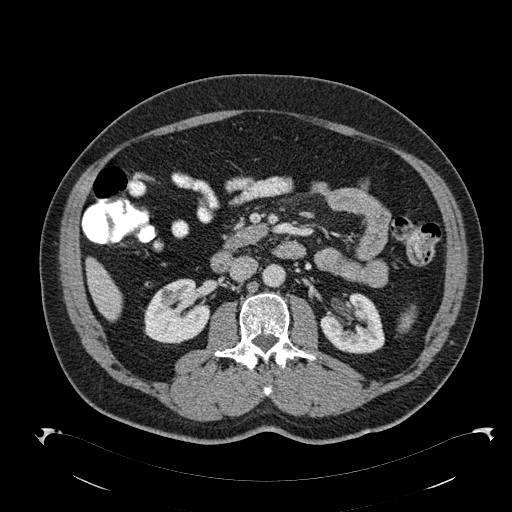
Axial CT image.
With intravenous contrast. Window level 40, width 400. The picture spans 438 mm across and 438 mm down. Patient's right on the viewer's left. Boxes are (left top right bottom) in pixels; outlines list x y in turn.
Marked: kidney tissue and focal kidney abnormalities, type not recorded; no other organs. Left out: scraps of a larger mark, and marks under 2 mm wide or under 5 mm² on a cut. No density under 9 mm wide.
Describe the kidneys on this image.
Right kidney tissue: outline (181 280 193 281 193 290 185 299 176 301 169 309 176 313 179 318 185 318 186 315 194 308 200 306 208 306 209 313 207 322 203 330 193 338 173 342 178 343 160 343 146 335 145 315 147 307 154 297 158 294 161 294 161 298 164 300 171 300 173 298 173 292 171 290 168 290 166 286 174 284), cut through its interpolar region. Left kidney tissue: outline (354 294 359 294 368 298 374 304 379 313 382 332 384 334 384 345 381 348 374 349 368 353 352 353 345 351 332 343 324 334 322 328 323 320 326 317 336 318 340 321 341 327 347 332 353 332 359 330 363 325 367 323 367 321 362 312 355 304 351 303 350 301 351 296); the slice crosses its interpolar region.
The right kidney has an abnormality of 13 x 12 mm, anterior part, at (160 287 174 302); attenuation near 25 HU, hypodense to the adjacent parenchyma (120 HU).
No abnormality is recorded in the left kidney on this cut.